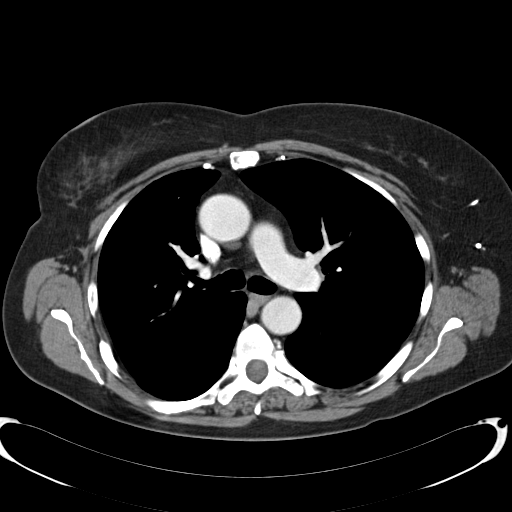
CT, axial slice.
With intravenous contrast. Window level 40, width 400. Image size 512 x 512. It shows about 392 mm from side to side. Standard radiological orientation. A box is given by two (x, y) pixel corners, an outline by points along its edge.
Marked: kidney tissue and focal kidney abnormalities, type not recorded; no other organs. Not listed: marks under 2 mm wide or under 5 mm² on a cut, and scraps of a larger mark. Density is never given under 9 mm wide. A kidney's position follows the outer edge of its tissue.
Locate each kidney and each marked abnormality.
The slice lies above the level of the kidneys, by roughly 19 cm; no kidney tissue is cut.